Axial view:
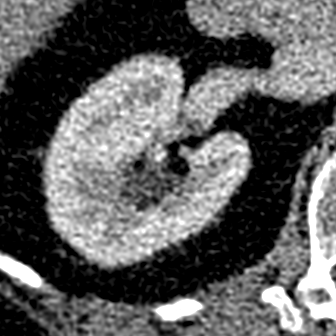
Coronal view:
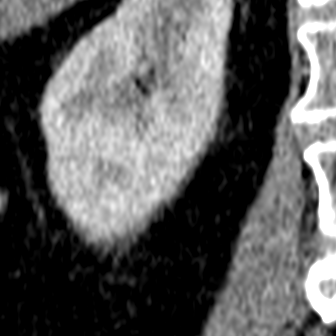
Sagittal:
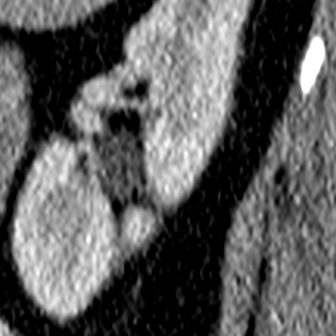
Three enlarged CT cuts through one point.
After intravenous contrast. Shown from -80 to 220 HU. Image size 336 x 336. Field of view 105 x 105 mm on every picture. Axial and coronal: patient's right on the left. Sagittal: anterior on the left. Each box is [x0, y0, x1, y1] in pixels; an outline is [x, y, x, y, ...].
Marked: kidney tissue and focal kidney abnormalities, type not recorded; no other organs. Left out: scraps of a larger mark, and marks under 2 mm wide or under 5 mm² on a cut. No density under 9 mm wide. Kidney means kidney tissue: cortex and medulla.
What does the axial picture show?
Right kidney tissue: [41, 55, 256, 269].
The right kidney shows no marked focal lesion here.
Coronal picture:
The right renal parenchyma is at [38, 0, 235, 241] (cut off by the picture's edge).
No focal lesion is recorded in the right kidney on this cut.
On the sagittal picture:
Right kidney tissue: in two parts, outline [54, 145, 60, 145, 68, 150, 73, 155, 77, 168, 84, 174, 91, 175, 95, 178, 100, 192, 109, 202, 109, 216, 115, 227, 122, 227, 126, 217, 134, 211, 145, 214, 152, 224, 150, 235, 139, 242, 118, 243, 116, 245, 112, 254, 112, 263, 104, 273, 99, 289, 89, 298, 82, 308, 64, 318, 57, 317, 54, 312, 41, 305, 31, 293, 19, 266, 14, 241, 14, 224, 19, 215, 25, 184, 40, 156, 47, 148] and outline [165, 0, 247, 0, 246, 11, 240, 20, 240, 25, 234, 39, 234, 58, 229, 77, 229, 97, 224, 101, 224, 111, 218, 126, 217, 136, 197, 172, 194, 182, 171, 199, 165, 198, 157, 189, 155, 178, 149, 173, 149, 134, 161, 115, 161, 103, 158, 99, 152, 97, 154, 90, 151, 81, 128, 73, 126, 43, 131, 38, 131, 33, 136, 31].
No focal lesion is recorded in the right kidney on this cut.